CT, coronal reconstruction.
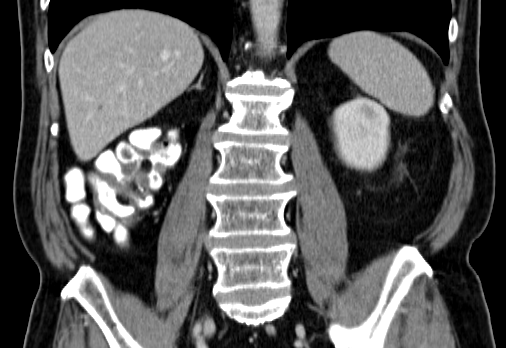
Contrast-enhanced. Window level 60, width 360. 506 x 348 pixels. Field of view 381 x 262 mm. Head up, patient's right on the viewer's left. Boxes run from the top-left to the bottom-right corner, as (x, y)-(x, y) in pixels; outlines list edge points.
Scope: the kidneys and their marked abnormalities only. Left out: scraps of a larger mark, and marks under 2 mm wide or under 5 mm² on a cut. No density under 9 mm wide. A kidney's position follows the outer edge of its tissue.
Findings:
The right kidney is not seen on this cut. Left kidney tissue: (330, 94)-(393, 173).
No focal lesion is recorded in the left kidney on this cut.